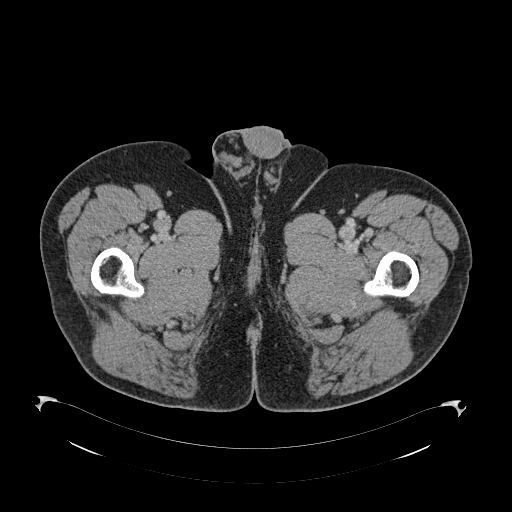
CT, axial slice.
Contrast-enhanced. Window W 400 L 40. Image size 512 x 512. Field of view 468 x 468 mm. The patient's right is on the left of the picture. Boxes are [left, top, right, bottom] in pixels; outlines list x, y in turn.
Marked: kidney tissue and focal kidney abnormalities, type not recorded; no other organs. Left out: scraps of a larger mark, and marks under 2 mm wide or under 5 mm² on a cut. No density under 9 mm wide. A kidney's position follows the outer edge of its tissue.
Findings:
No kidney is on this slice, which lies roughly 30 cm below the level of the kidneys.